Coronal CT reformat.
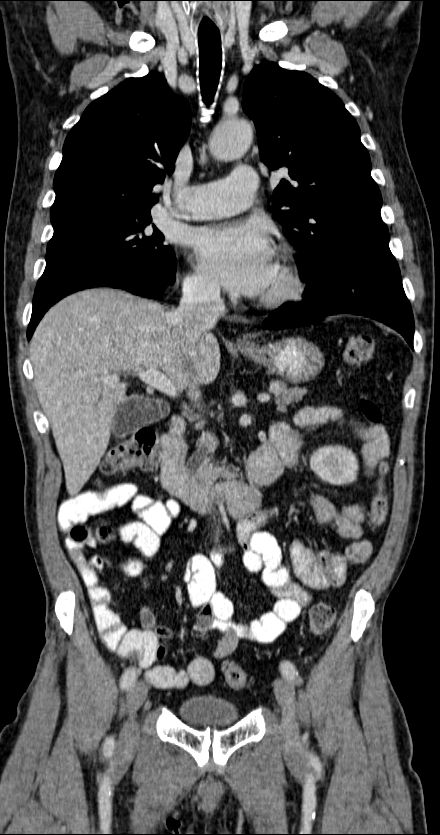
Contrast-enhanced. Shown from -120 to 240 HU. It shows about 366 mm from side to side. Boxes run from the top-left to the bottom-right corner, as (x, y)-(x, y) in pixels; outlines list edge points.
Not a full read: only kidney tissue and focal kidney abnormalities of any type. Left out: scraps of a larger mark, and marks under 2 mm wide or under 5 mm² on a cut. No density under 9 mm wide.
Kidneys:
The right kidney is not seen on this cut. The left renal parenchyma is at (308, 443)-(359, 485).
The left kidney shows no marked lesion here.